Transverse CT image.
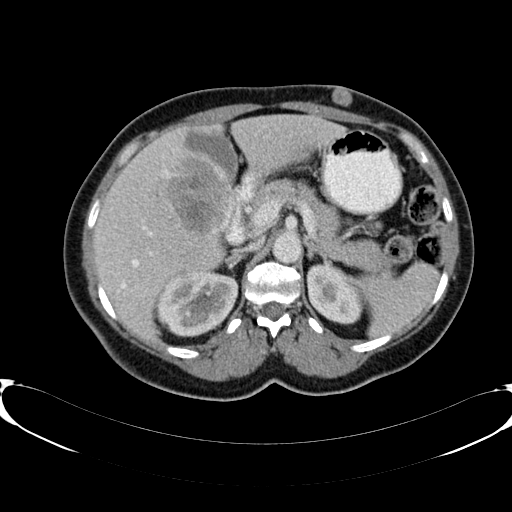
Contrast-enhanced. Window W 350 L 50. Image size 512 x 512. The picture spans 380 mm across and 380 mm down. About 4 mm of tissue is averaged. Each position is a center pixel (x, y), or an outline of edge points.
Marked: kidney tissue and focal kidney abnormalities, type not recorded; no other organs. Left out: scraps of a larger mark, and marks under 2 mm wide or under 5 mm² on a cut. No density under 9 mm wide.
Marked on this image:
Right kidney tissue: outline (196, 270) (220, 276) (226, 276) (232, 279) (235, 282) (236, 286) (238, 286) (236, 298) (227, 317) (218, 326) (197, 336) (178, 335) (168, 330) (168, 325) (160, 321) (158, 316) (159, 303) (163, 291) (171, 280) (180, 273), at the level of its upper third. Left kidney tissue: outline (321, 264) (333, 265) (334, 267) (340, 269) (343, 274) (342, 275) (350, 283) (350, 285) (356, 288) (358, 292) (358, 297) (360, 298) (361, 305) (361, 315) (356, 322) (340, 323) (331, 321) (330, 319) (326, 318) (324, 315) (319, 313) (311, 303) (307, 291) (307, 275) (309, 274) (311, 267) (313, 267) (314, 265), cut through its upper third.
- Focal lesion of the right kidney, at center (165, 325); seen only at its margin on this cut.
- Focal lesion of the right kidney, at center (188, 286); only its edge is cut here.
No focal lesion is recorded in the left kidney on this cut.